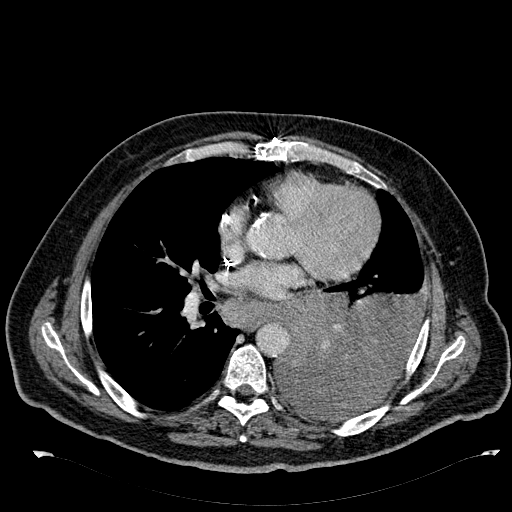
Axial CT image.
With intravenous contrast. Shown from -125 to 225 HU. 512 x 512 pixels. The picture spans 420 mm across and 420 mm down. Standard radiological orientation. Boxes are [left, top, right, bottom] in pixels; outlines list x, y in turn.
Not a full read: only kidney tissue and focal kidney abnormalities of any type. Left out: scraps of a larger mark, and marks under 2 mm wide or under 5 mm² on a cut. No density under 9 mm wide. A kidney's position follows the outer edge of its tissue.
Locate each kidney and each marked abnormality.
The slice lies above the level of the kidneys, by roughly 14 cm; no kidney tissue is cut.